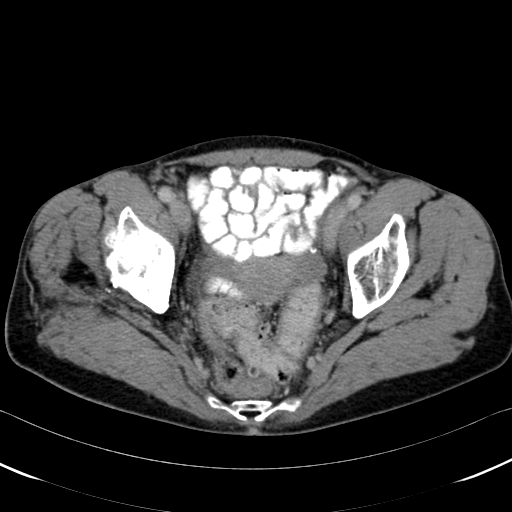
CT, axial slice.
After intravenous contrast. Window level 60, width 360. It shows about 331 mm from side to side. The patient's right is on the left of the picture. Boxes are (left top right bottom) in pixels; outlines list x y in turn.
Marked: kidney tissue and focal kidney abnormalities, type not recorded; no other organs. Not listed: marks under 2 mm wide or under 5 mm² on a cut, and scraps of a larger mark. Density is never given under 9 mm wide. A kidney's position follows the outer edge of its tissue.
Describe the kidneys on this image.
No kidney is on this slice, which lies about 8 cm below the level of the kidneys.